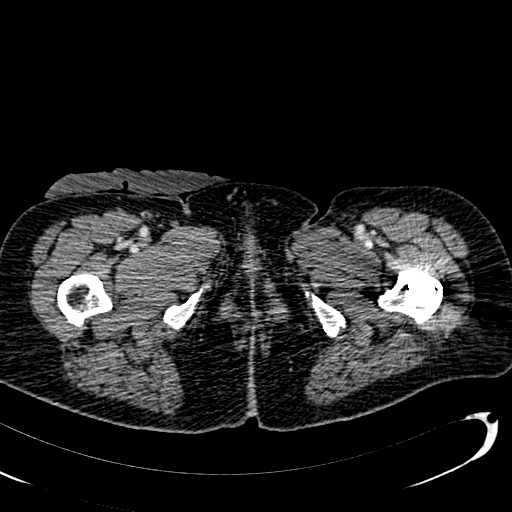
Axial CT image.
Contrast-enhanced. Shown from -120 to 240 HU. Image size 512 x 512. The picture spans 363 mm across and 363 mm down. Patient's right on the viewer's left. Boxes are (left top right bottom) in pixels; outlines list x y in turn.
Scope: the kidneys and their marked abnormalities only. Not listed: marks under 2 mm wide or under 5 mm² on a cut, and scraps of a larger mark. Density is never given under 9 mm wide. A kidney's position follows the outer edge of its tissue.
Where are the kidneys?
No kidney is on this slice, which lies about 19 cm below the level of the kidneys.
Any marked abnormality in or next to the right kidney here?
No.
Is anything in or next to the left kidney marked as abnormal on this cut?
No.